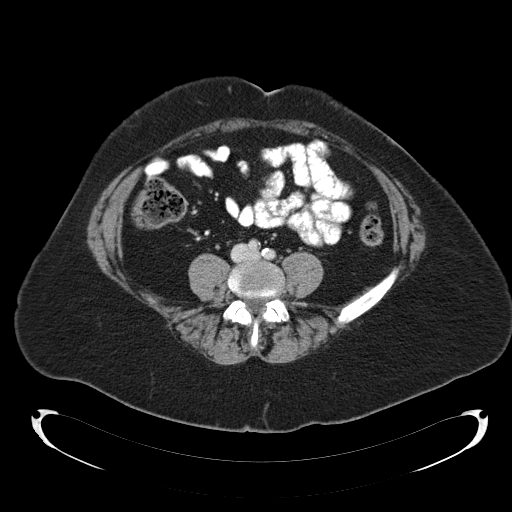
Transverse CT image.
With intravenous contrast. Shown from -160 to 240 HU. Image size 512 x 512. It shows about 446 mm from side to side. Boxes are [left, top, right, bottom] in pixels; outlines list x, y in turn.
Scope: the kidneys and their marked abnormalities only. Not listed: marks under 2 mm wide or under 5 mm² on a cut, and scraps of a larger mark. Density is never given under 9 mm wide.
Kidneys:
This slice is less than 3 cm below the level of the kidneys and shows no kidney.